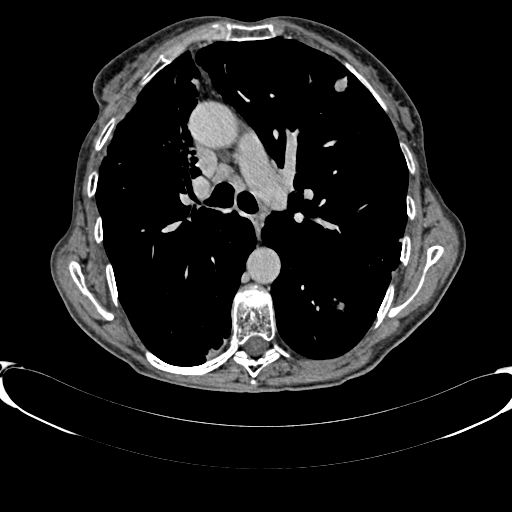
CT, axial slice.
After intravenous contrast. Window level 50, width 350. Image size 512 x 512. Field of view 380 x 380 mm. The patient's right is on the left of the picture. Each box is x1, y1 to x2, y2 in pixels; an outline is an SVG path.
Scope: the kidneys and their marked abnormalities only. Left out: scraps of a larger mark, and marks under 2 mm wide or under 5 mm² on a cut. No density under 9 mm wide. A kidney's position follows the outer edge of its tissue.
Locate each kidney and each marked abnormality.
No kidney is on this slice, which lies roughly 12 cm above the level of the kidneys.